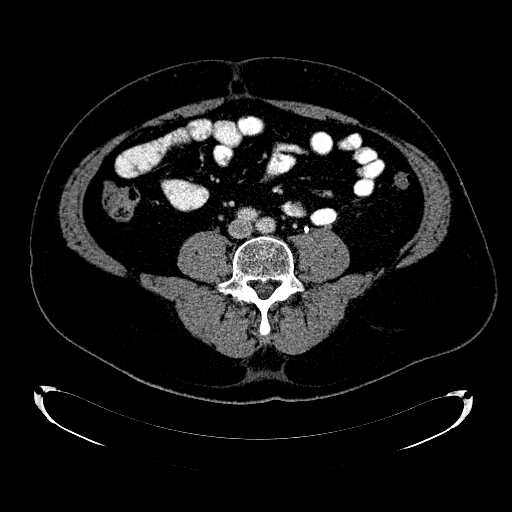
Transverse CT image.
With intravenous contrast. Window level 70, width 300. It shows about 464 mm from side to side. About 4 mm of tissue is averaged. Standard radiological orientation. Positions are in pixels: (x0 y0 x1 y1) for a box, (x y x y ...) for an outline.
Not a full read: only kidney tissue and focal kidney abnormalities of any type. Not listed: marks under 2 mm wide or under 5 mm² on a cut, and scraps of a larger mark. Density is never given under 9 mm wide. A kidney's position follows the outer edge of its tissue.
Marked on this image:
The slice lies below the level of the kidneys, by about 3 cm; no kidney tissue is cut.